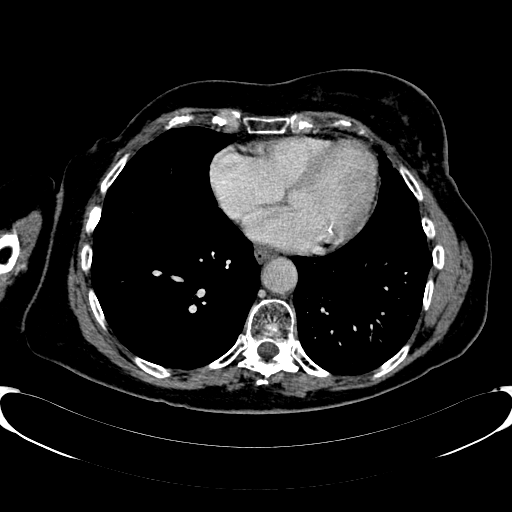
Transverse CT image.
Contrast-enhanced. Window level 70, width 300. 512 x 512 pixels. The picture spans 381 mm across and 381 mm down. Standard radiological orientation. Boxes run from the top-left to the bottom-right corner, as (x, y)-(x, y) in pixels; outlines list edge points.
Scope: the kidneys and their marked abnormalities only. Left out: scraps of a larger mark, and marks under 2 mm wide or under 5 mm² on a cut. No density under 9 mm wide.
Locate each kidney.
This slice is roughly 5 cm above the level of the kidneys and shows no kidney.
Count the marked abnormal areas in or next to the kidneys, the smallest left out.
None.